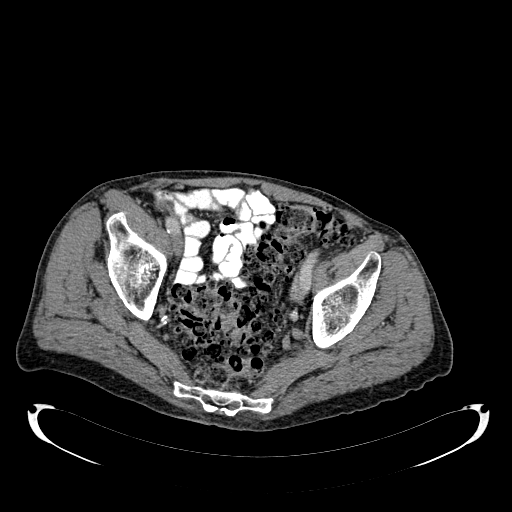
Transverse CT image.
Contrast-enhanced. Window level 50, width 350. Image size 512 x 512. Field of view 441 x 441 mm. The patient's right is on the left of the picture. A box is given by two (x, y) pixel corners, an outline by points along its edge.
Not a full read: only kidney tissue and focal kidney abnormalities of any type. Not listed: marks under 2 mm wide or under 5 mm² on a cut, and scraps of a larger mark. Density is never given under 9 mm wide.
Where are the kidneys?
This slice is roughly 9 cm below the level of the kidneys and shows no kidney.
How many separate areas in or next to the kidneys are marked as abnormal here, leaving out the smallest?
None.